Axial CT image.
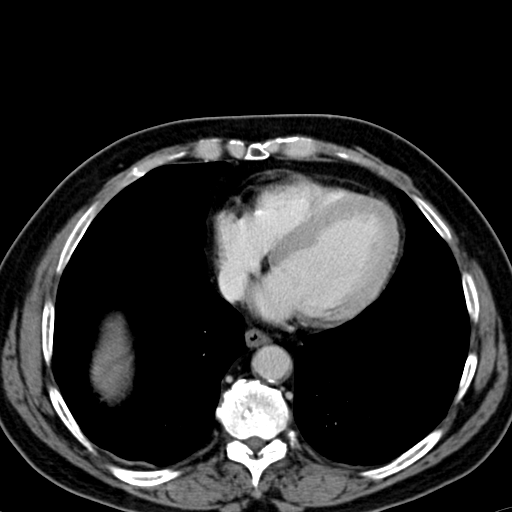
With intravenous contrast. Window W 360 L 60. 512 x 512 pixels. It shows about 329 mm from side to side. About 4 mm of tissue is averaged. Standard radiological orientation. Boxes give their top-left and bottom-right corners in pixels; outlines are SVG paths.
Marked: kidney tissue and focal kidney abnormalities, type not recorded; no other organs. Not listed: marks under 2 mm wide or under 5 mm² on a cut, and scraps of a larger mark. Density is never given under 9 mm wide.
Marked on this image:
The slice lies above the level of the kidneys, by about 6 cm; no kidney tissue is cut.